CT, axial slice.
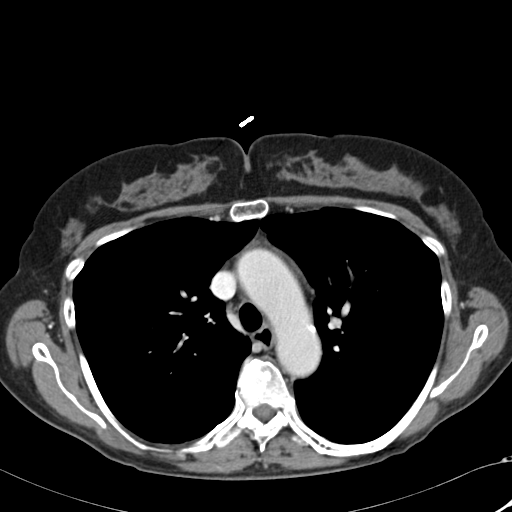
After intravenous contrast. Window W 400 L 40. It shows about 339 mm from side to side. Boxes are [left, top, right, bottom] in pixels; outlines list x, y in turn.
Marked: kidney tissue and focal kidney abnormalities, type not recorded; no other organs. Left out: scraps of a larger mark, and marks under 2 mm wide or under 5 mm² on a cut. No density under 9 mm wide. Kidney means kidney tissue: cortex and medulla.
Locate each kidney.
This slice is roughly 18 cm above the level of the kidney and shows no kidney.
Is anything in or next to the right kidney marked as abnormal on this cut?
No.
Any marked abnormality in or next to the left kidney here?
No.